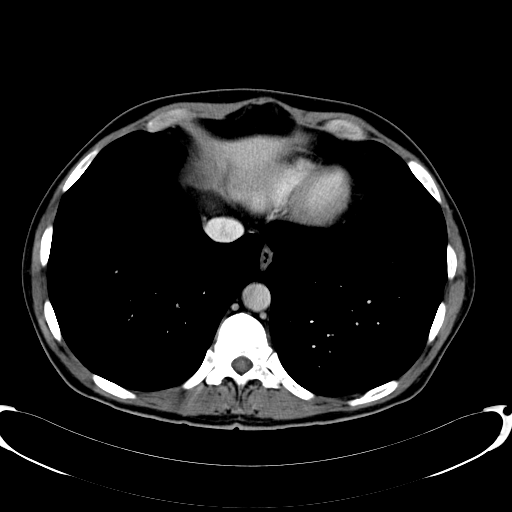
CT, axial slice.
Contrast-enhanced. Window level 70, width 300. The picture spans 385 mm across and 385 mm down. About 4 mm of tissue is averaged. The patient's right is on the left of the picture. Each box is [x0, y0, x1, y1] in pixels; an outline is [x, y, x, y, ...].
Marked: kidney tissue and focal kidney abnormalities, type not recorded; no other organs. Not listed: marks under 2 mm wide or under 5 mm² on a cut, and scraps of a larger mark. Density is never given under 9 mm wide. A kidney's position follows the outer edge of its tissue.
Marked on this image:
This slice is about 6 cm above the level of the kidneys and shows no kidney.